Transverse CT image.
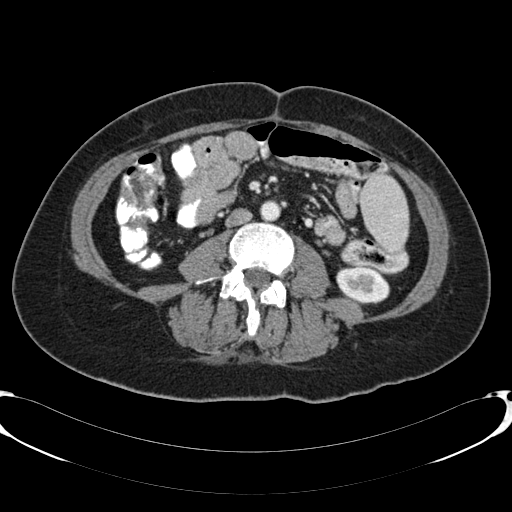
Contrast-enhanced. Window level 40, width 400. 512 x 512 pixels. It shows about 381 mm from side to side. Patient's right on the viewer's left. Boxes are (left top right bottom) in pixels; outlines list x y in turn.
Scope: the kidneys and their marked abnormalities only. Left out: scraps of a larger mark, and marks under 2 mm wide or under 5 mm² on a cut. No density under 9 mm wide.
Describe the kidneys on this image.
The right kidney is not seen on this cut. Left kidney tissue: outline (354 267 364 267 375 271 379 274 388 283 390 288 389 295 379 302 368 304 361 303 352 297 346 295 337 283 338 273 345 269); the slice crosses its lower pole.
No focal abnormality is marked in the left kidney on this image.